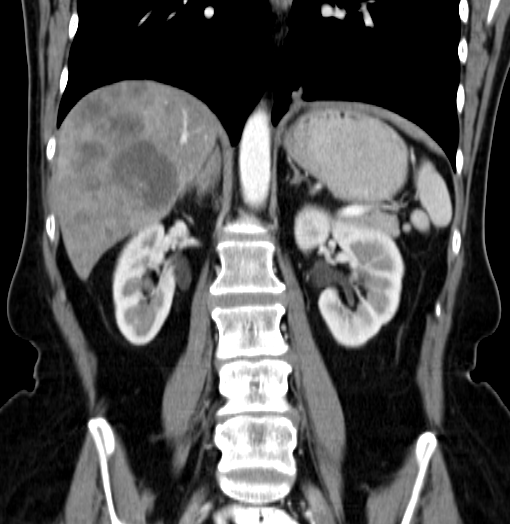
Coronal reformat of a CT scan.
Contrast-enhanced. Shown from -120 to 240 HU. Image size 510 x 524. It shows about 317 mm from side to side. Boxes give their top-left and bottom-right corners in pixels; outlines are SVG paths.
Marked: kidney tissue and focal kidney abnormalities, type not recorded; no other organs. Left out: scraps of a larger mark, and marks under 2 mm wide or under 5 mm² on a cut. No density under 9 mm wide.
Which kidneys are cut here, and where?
The right renal parenchyma is at x1=111 y1=222 x2=177 y2=347. Left kidney x1=293 y1=205 x2=406 y2=350.
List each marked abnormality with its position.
No focal abnormality is marked in either kidney on this image.